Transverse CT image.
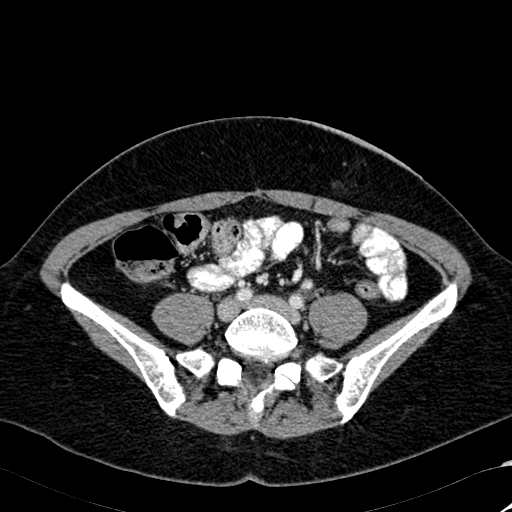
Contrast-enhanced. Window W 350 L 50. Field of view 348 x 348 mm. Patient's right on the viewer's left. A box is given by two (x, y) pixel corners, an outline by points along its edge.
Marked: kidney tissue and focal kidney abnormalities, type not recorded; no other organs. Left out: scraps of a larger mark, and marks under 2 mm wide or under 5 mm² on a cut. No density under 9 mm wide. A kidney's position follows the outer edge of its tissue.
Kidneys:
No kidney is on this slice, which lies less than 3 cm below the level of the kidneys.